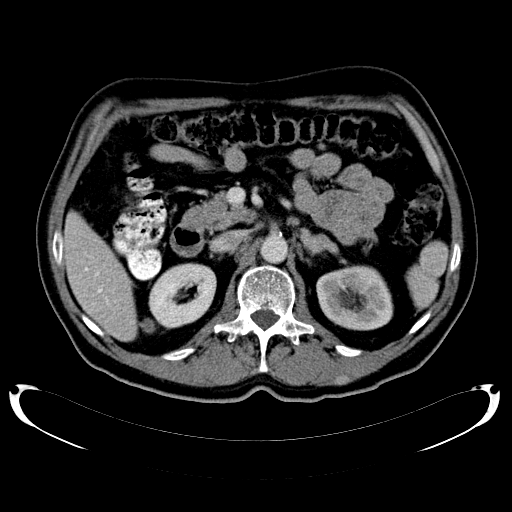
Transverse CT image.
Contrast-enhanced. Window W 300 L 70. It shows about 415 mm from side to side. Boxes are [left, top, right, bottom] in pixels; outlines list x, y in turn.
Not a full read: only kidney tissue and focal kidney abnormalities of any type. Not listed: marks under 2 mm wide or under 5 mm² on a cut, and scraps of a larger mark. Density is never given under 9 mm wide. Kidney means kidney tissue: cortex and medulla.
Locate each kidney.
Right kidney [148, 262, 219, 329]. Left kidney tissue: [314, 264, 394, 333]; the slice crosses its upper pole.
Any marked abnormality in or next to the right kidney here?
No. No focal abnormality is marked in the right kidney on this image.
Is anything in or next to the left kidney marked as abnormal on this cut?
No. No lesion is recorded in the left kidney on this cut.